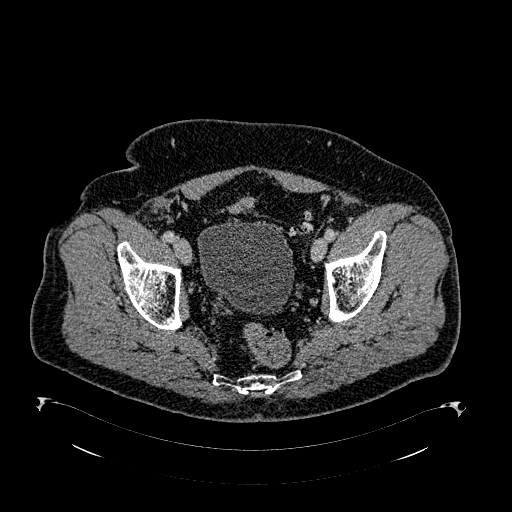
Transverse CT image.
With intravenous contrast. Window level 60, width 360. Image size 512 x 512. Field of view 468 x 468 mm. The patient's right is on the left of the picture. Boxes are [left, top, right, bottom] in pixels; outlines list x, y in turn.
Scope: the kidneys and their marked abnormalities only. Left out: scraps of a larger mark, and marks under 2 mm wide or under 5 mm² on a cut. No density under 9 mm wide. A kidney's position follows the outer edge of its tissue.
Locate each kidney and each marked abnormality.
This slice is about 18 cm below the level of the kidneys and shows no kidney.